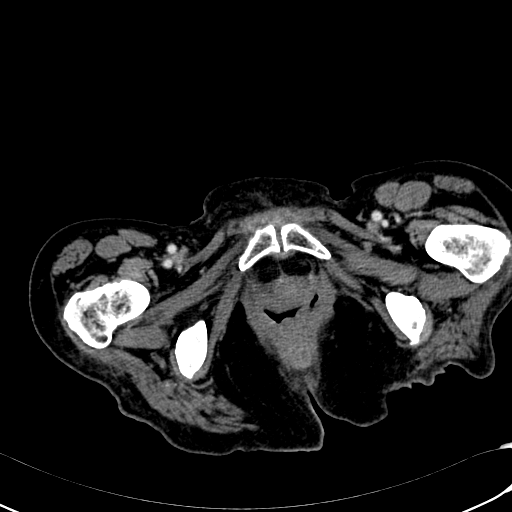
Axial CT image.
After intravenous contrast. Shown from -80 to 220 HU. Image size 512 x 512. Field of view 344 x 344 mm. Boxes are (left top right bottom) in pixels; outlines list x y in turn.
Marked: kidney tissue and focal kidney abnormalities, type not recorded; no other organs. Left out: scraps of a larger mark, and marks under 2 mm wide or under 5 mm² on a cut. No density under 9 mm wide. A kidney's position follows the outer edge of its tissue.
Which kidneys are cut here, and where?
No kidney is on this slice, which lies about 20 cm below the level of the kidneys.
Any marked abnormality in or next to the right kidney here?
No.
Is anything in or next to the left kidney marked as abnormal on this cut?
No.